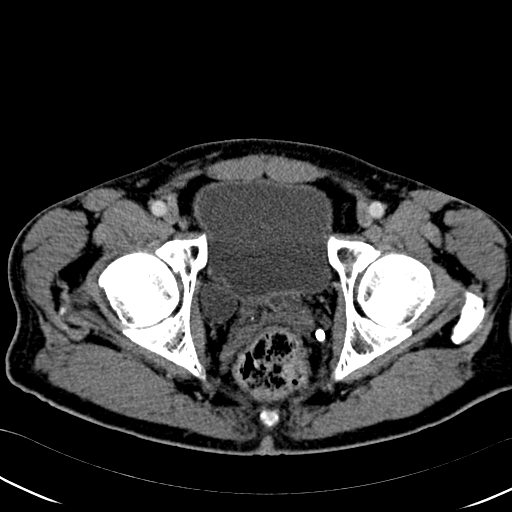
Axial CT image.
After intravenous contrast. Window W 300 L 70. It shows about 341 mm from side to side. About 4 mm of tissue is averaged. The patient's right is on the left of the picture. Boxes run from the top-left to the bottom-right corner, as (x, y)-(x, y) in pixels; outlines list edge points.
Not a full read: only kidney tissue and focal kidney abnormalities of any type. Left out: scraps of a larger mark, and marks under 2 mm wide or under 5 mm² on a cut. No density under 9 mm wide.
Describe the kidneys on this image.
This slice is roughly 18 cm below the level of the kidneys and shows no kidney.